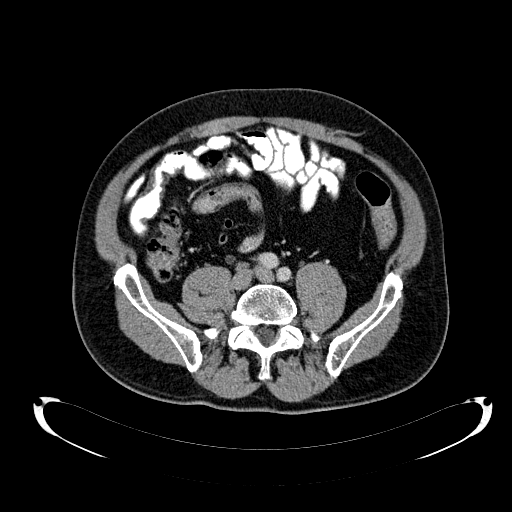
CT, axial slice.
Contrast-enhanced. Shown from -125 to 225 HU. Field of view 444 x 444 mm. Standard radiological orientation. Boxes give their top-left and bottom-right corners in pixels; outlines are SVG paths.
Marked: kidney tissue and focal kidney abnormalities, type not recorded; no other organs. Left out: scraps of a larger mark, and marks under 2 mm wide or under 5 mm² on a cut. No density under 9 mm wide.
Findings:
No kidney is on this slice, which lies roughly 4 cm below the level of the kidneys.